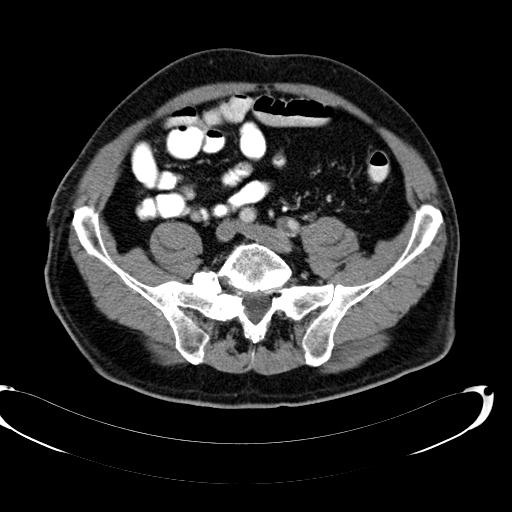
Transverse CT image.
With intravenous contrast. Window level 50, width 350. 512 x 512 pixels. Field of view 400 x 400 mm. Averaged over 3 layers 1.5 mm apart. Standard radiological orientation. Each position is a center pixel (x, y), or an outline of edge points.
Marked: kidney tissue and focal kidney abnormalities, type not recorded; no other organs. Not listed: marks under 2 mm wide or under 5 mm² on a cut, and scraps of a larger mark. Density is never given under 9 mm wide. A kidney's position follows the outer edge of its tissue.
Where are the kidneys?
This slice is about 6 cm below the level of the kidney and shows no kidney.
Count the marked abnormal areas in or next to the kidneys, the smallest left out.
None.